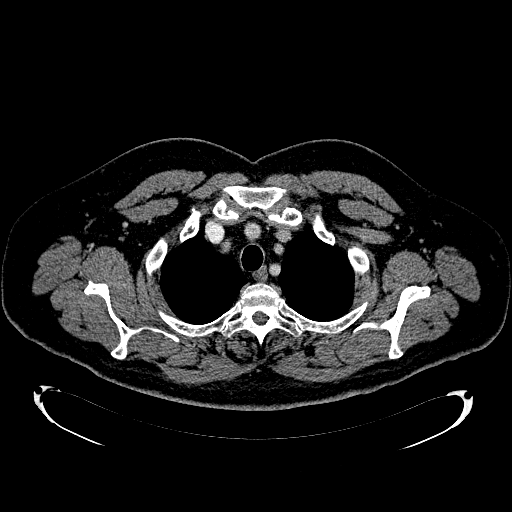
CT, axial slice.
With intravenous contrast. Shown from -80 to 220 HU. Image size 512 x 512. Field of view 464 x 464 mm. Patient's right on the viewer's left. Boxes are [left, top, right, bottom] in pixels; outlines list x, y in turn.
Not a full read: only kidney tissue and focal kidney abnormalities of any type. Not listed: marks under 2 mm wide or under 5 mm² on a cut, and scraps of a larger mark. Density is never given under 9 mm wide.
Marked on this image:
No kidney is on this slice, which lies about 25 cm above the level of the kidneys.